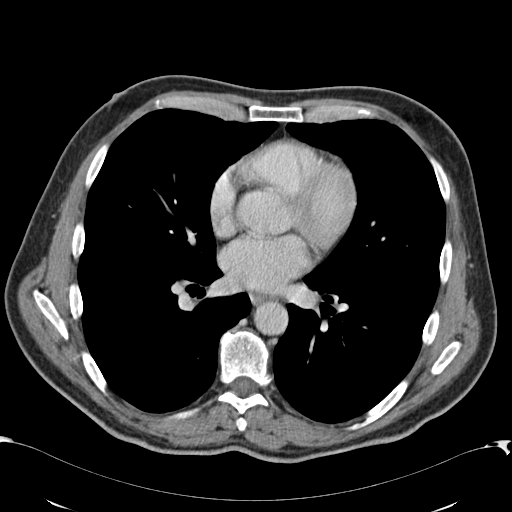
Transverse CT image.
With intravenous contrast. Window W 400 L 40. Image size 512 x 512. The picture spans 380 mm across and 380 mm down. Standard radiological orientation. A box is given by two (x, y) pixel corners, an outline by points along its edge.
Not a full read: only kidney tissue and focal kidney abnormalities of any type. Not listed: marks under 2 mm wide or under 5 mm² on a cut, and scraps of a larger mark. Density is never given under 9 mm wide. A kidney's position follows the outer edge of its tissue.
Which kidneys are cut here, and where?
The slice lies above the level of the kidneys, by about 9 cm; no kidney tissue is cut.
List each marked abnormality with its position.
None.